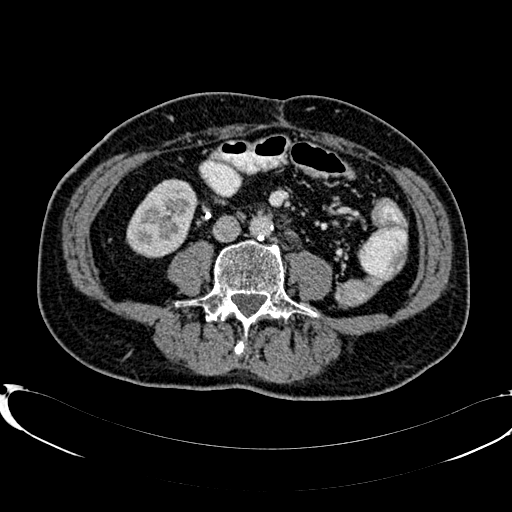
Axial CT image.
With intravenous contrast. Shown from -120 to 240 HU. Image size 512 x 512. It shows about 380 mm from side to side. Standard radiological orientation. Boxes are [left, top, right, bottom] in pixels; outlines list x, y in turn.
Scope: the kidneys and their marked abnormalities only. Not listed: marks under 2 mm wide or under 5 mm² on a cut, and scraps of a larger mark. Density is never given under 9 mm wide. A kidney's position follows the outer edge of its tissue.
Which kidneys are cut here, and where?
The right renal parenchyma is at [125, 177, 199, 261]; the slice crosses its lower third. The left kidney is not seen on this cut.
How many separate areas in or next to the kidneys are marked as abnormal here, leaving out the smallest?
None.
No focal lesion is recorded in the right kidney on this cut.